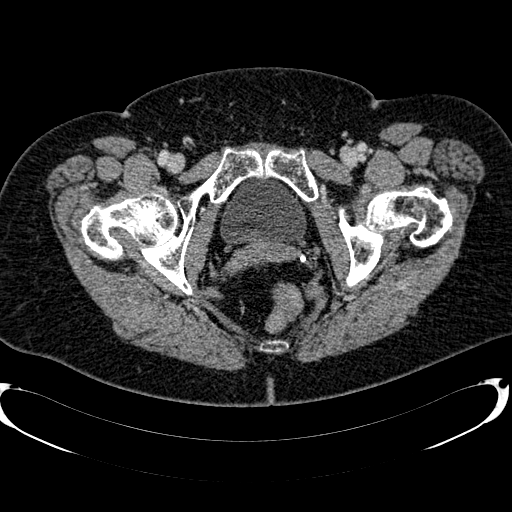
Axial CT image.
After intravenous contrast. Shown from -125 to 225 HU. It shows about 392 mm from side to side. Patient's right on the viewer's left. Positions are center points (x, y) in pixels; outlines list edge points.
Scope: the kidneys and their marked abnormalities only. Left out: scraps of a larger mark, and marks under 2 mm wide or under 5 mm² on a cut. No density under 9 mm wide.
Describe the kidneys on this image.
No kidney is on this slice, which lies roughly 17 cm below the level of the kidneys.